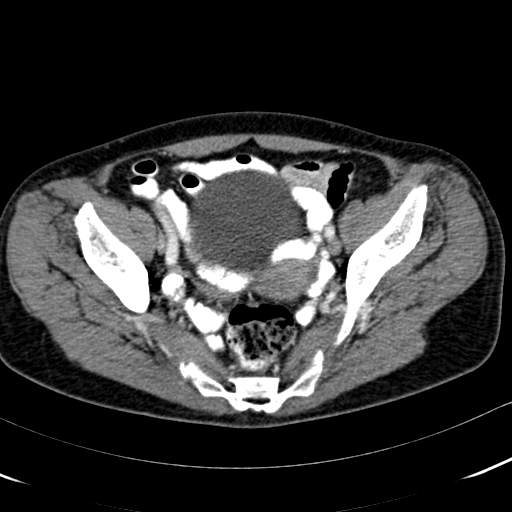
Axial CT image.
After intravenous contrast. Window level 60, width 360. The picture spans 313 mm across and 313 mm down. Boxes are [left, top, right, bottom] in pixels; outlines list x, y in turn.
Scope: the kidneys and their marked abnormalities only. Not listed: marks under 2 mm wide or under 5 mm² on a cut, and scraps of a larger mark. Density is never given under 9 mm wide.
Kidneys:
The slice lies below the level of the kidneys, by about 12 cm; no kidney tissue is cut.